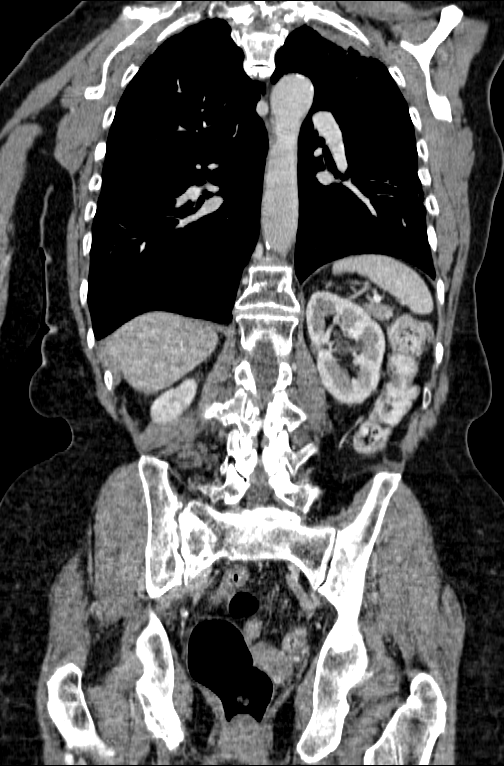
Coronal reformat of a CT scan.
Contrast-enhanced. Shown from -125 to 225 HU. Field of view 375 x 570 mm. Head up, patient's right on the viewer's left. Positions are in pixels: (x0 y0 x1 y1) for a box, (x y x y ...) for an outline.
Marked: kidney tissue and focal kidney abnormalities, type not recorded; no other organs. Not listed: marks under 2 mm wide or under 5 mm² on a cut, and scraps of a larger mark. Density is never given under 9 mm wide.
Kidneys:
The right renal parenchyma is at (148 377 197 421). The left renal parenchyma is at (304 288 387 405).
No focal abnormality is marked in either kidney on this image.